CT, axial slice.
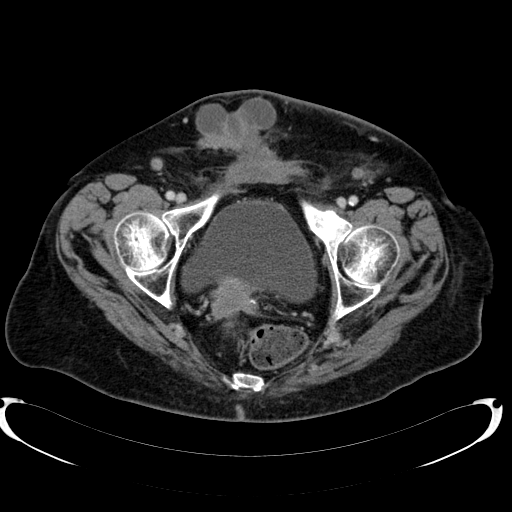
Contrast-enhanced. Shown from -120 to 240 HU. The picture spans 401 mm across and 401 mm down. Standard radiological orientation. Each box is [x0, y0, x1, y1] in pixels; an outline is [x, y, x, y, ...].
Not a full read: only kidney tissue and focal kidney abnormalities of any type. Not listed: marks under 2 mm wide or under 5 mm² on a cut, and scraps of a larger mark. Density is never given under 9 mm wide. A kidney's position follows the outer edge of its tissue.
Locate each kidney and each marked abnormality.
The slice lies below the level of the kidneys, by about 13 cm; no kidney tissue is cut.